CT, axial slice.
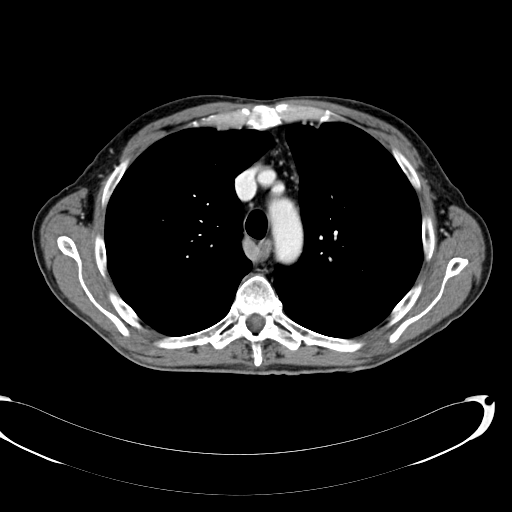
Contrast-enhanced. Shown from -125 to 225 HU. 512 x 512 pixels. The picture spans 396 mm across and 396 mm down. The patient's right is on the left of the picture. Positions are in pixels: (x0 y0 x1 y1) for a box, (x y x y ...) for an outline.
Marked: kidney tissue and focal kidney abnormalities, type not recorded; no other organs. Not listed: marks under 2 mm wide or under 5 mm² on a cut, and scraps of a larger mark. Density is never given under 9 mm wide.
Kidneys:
This slice is roughly 18 cm above the level of the kidney and shows no kidney.